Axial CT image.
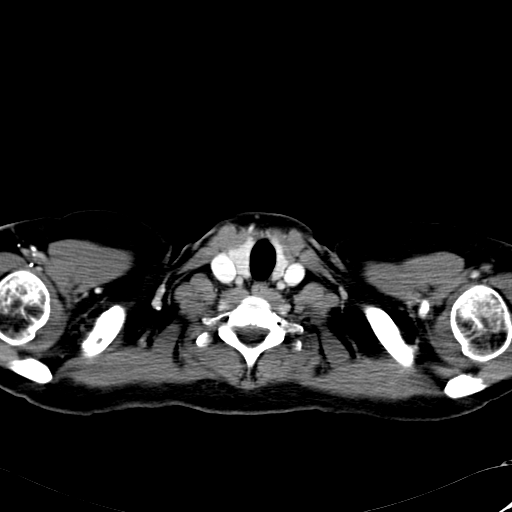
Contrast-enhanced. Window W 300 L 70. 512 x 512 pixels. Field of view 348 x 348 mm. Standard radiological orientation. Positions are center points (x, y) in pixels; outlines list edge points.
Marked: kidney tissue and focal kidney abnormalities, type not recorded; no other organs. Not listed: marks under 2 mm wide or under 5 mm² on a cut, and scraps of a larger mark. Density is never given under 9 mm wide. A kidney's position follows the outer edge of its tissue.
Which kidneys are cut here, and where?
No kidney is on this slice, which lies about 27 cm above the level of the kidneys.
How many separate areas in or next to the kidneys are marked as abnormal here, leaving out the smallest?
None.